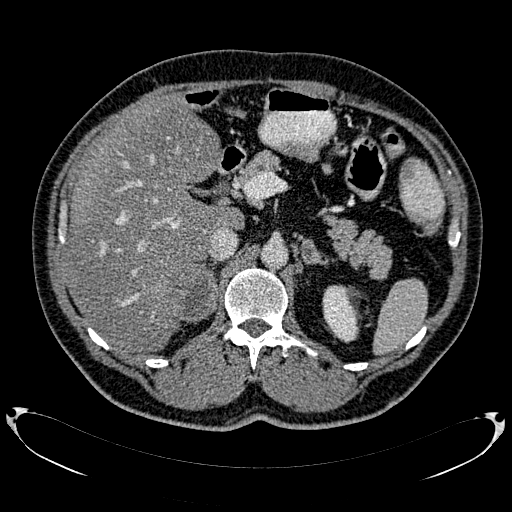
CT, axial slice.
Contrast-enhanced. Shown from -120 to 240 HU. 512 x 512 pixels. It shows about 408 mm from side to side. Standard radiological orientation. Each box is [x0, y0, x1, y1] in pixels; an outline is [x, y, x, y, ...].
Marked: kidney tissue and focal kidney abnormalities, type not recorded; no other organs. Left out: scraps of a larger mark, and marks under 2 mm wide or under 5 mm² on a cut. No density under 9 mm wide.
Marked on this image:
The right kidney is not seen on this cut. Left kidney tissue: [321, 284, 361, 343]; the slice crosses its upper third.
No abnormality is recorded in the left kidney on this cut.